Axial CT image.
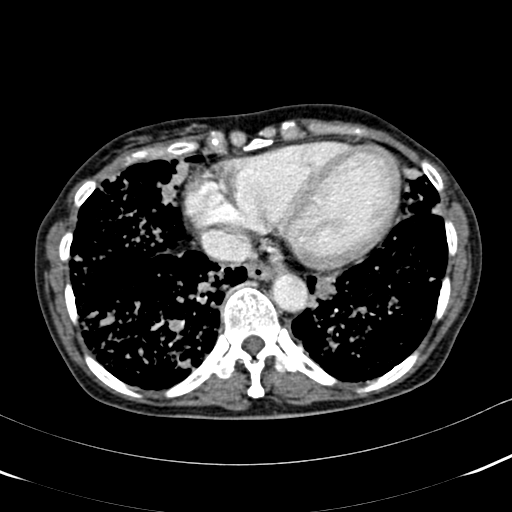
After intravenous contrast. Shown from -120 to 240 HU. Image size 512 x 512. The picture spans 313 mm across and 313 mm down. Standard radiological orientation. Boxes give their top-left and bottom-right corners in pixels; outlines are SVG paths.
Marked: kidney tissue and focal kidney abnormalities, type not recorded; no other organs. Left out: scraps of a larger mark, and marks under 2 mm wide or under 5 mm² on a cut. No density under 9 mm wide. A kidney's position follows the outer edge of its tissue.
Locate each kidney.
No kidney is on this slice, which lies about 5 cm above the level of the kidneys.
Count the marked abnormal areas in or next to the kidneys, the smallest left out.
None.